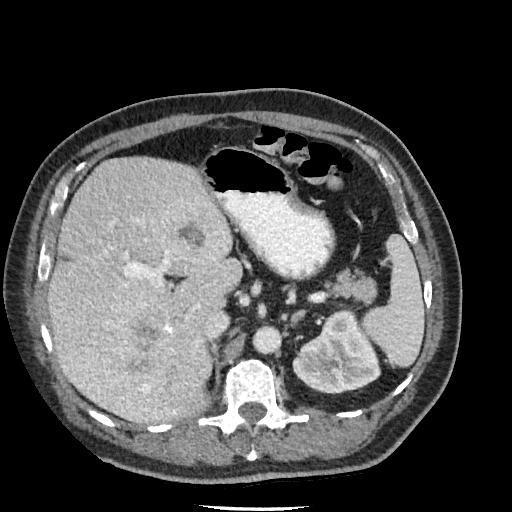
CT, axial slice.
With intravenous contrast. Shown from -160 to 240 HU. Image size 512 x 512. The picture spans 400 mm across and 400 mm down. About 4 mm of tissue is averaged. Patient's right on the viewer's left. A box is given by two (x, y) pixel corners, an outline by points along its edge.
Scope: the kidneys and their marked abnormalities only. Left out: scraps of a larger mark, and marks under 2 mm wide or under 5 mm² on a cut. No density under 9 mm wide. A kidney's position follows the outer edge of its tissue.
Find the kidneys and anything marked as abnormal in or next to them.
The right renal fossa holds no kidney. Left kidney (291, 310)-(381, 395), cut through its upper pole.
The left kidney shows no marked focal abnormality here.